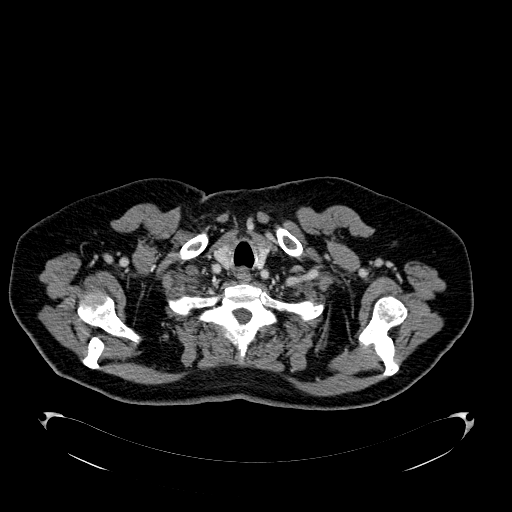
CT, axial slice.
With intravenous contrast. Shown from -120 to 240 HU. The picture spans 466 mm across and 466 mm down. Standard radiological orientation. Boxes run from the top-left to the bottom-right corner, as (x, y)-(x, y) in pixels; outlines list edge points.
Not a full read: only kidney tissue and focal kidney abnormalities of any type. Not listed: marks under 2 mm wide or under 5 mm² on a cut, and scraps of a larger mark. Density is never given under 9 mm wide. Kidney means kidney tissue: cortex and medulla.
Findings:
The slice lies above the level of the kidneys, by about 30 cm; no kidney tissue is cut.